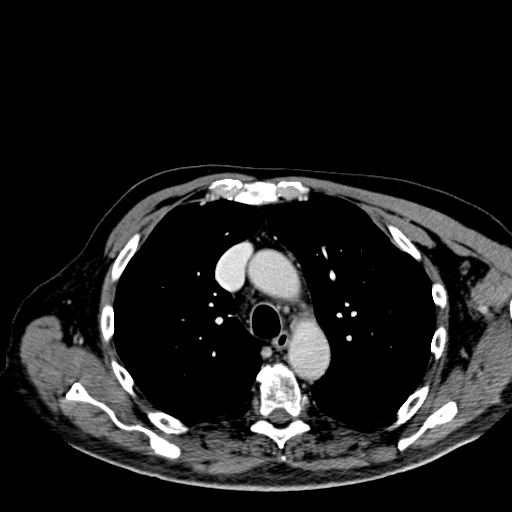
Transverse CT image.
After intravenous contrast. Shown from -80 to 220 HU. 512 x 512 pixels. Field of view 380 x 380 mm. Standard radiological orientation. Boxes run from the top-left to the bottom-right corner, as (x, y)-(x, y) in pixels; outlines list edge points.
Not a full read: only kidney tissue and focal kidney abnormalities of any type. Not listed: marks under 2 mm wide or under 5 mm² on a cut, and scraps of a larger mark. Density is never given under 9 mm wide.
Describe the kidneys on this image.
The slice lies above the level of the kidney, by roughly 19 cm; no kidney tissue is cut.